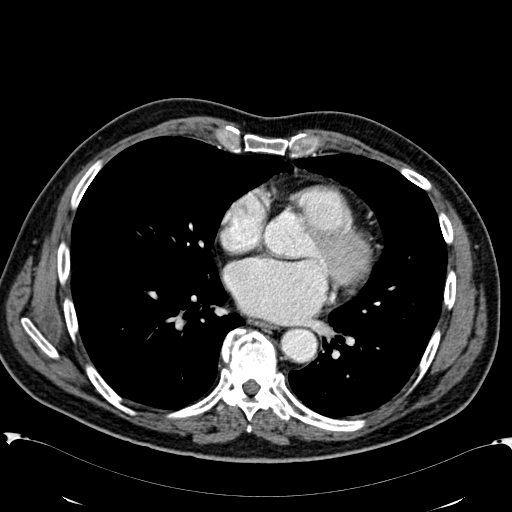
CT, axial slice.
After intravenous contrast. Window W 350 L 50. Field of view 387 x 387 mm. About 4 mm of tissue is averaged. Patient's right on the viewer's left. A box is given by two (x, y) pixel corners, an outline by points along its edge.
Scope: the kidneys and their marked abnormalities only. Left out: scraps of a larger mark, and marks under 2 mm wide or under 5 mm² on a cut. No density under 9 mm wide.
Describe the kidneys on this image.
This slice is about 10 cm above the level of the kidneys and shows no kidney.